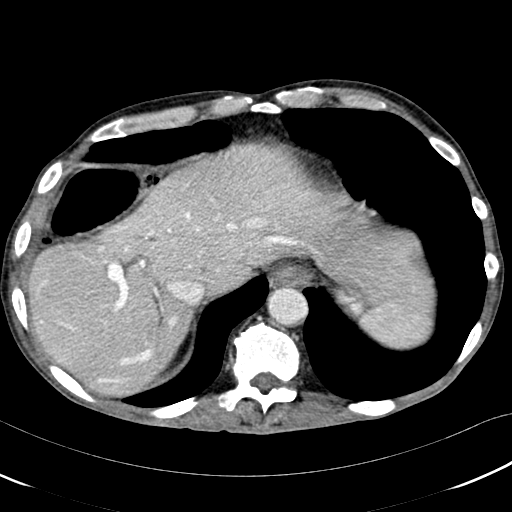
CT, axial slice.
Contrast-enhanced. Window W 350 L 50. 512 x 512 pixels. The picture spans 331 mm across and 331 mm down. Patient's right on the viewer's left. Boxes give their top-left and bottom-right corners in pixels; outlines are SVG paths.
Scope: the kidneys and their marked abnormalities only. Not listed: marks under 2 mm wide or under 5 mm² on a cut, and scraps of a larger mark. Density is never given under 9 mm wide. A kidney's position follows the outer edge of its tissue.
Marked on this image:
The slice lies above the level of the kidneys, by less than 3 cm; no kidney tissue is cut.